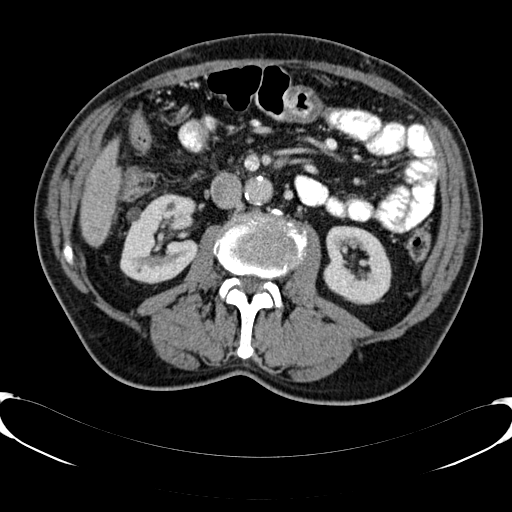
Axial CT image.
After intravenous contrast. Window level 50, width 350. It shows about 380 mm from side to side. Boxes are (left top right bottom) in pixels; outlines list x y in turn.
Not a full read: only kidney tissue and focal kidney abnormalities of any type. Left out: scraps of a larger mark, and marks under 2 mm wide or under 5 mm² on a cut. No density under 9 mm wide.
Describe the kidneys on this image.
Right kidney tissue: outline (165 194 178 194 177 195 180 197 188 197 194 203 195 210 192 214 188 216 176 213 171 213 157 226 155 229 155 234 153 236 153 246 149 253 149 260 154 264 160 263 165 259 166 249 169 245 184 240 193 240 196 242 199 246 199 251 189 264 175 277 155 284 138 281 128 275 125 275 124 273 123 274 120 269 123 247 131 228 135 222 140 218 141 214 151 203 165 196), cut through its mid portion. Left kidney tissue: (322 224 393 306).
The right kidney has a focal abnormality of 12 by 10 mm, anterolateral part, at (126 207 144 225); average density 10 HU, close to water in density, hypodense to the adjacent parenchyma (140 HU). Right renal focal abnormality, at (137 267 143 273); smaller than 5 mm in this plane. Focal abnormality of the right kidney, at (165 201 176 212); seen only at its margin on this cut.
The left kidney shows no marked focal abnormality here.
Summary: three marked focal abnormalities.